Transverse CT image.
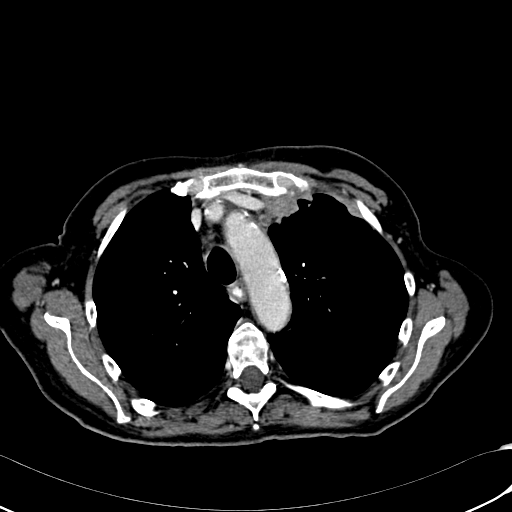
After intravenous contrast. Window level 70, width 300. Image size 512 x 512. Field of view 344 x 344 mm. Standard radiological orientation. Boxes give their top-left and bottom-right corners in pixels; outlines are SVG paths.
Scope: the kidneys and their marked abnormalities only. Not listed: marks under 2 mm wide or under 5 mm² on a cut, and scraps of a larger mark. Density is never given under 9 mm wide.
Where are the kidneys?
This slice is roughly 17 cm above the level of the kidneys and shows no kidney.
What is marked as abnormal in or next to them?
None.